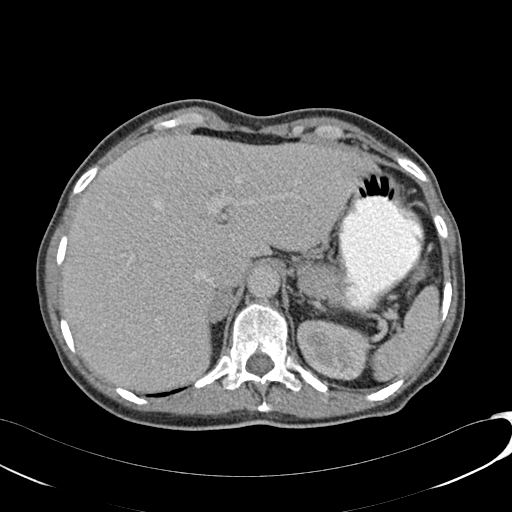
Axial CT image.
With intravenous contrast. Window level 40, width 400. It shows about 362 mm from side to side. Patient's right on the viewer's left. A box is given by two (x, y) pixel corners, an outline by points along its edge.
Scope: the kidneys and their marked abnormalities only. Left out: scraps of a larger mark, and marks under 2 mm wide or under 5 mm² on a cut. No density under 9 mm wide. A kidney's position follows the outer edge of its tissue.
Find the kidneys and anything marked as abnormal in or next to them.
No right kidney on this image. Left kidney tissue: (295, 320)-(368, 381), at the level of its upper pole.
No focal abnormality is marked in the left kidney on this image.